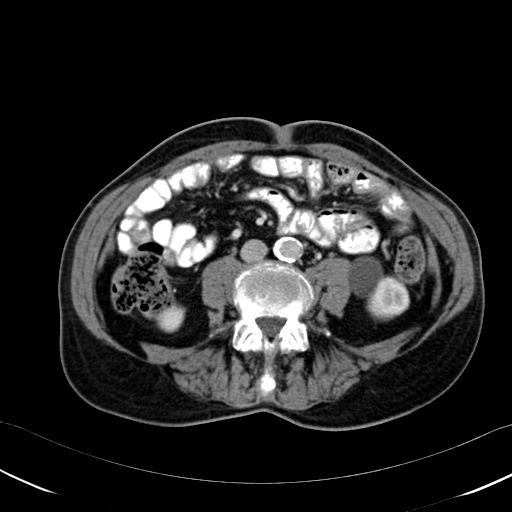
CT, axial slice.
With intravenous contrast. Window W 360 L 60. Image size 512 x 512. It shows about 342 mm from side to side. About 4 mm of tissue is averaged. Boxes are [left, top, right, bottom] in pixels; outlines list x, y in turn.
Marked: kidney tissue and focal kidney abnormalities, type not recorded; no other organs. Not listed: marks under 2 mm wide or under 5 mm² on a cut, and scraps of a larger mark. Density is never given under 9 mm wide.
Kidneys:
Right kidney tissue: outline [175, 304, 176, 305, 181, 305, 184, 308, 183, 323, 181, 324, 180, 328, 176, 329, 175, 331, 165, 331, 160, 326, 159, 321, 157, 320, 157, 314, 160, 311, 164, 310, 165, 308, 170, 307, 171, 305]; the slice crosses its lower pole. Left kidney tissue: outline [383, 275, 392, 278, 398, 284, 401, 282, 401, 284, 403, 284, 404, 287, 406, 287, 406, 290, 409, 295, 409, 307, 405, 309, 405, 308, 403, 312, 402, 311, 400, 313, 400, 315, 395, 317, 382, 317, 375, 315, 368, 307, 365, 299, 373, 293, 376, 286, 383, 278], cut through its lower pole.
[{"finding": "lesion", "kidney": "left", "site": "anteromedial part", "size": "29 mm", "density": "about 5 HU inside, close to water in density", "location": "[346, 255, 385, 300]"}]
The right kidney shows no marked lesion here.